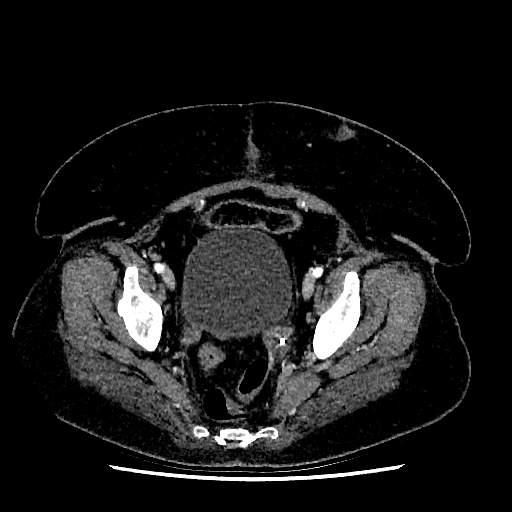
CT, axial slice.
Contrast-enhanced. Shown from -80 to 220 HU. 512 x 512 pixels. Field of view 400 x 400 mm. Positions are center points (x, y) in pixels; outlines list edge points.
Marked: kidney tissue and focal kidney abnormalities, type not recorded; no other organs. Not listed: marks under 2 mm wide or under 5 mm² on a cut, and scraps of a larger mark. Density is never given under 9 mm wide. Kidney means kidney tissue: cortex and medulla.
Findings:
No kidney is on this slice, which lies roughly 10 cm below the level of the kidneys.